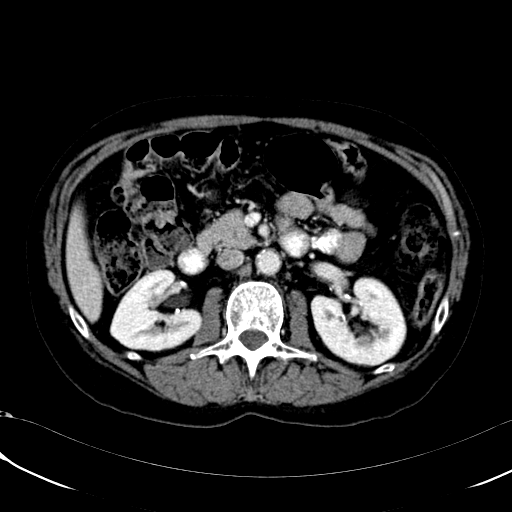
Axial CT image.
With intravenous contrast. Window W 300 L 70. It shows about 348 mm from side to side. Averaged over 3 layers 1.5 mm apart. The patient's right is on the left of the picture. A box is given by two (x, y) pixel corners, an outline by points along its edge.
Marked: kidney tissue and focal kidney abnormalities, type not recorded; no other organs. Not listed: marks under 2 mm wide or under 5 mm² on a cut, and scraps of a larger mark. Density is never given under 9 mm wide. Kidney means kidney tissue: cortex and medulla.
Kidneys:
Right kidney tissue: (108, 269)-(203, 353), cut through its middle third. The left renal parenchyma is at (309, 276)-(408, 367).
No focal abnormality is recorded in either kidney on this cut.